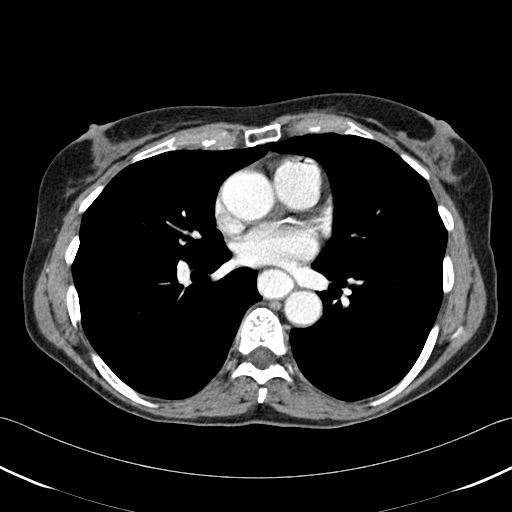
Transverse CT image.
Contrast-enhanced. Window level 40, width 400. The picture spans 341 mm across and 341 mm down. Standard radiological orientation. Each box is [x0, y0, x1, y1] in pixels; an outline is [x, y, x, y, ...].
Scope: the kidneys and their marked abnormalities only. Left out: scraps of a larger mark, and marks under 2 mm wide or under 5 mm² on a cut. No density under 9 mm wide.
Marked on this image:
This slice is about 9 cm above the level of the kidneys and shows no kidney.